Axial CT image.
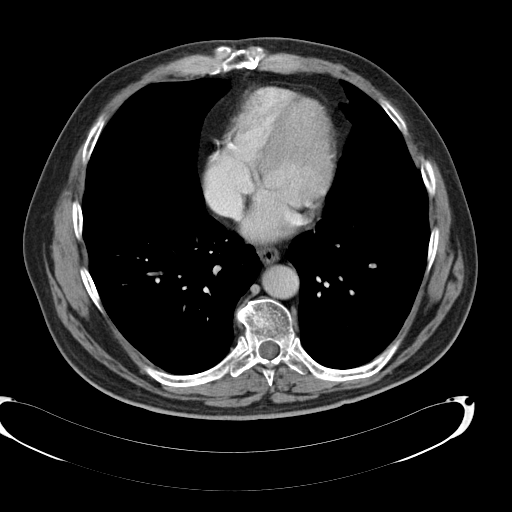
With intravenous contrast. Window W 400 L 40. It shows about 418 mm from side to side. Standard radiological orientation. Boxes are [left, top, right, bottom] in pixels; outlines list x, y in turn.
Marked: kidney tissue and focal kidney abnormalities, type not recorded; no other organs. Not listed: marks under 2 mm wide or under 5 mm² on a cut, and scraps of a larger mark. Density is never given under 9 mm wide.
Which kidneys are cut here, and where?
The slice lies above the level of the kidneys, by about 10 cm; no kidney tissue is cut.
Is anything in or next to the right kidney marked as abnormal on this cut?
No.
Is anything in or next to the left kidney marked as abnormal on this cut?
No.